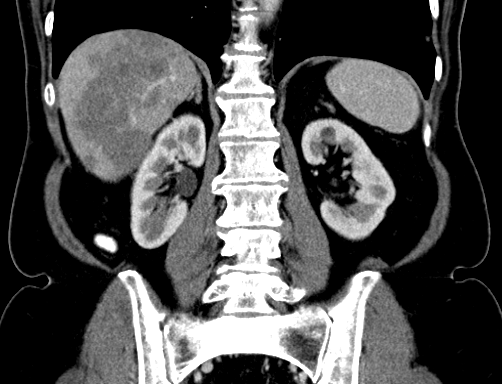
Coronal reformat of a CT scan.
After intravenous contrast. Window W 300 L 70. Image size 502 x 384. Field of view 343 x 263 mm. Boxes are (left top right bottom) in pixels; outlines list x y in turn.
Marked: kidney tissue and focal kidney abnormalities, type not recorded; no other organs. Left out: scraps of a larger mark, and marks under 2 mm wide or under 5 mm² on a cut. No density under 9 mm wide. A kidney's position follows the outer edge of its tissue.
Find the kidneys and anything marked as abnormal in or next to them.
Right kidney tissue: outline (183 115 194 115 202 121 206 130 206 156 202 165 196 167 191 163 187 156 182 151 180 150 175 155 174 161 166 168 166 172 168 177 159 187 155 195 167 202 184 202 186 204 187 213 182 225 171 237 158 248 147 249 139 245 132 234 131 194 133 190 133 182 142 160 151 151 159 134 166 127). Left kidney tissue: outline (320 119 333 119 339 121 354 130 383 165 394 185 394 201 385 211 382 220 378 226 371 233 362 238 347 238 324 221 321 212 322 203 325 200 328 200 333 202 337 206 343 208 350 206 355 201 358 195 361 184 354 177 354 159 349 154 345 154 337 147 325 143 322 145 322 147 327 152 325 159 322 162 313 165 307 162 301 144 302 135 310 124).
No lesion is recorded in either kidney on this cut.